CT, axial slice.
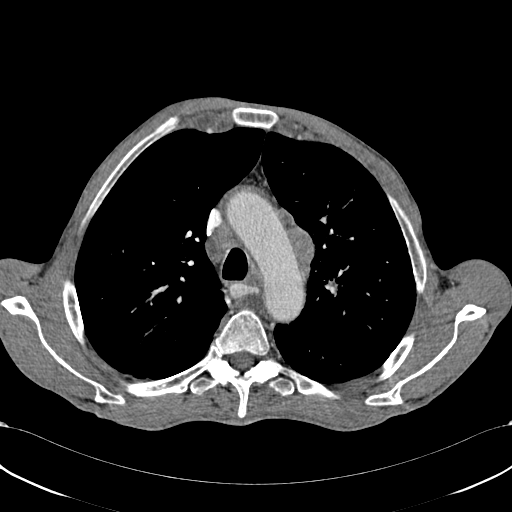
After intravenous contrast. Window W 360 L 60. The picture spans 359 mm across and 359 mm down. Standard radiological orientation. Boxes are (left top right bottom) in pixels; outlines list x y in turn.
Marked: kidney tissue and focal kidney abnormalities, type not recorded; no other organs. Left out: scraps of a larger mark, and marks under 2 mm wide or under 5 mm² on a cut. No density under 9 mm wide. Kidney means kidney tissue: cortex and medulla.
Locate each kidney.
No kidney is on this slice, which lies roughly 23 cm above the level of the kidney.
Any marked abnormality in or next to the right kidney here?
No.
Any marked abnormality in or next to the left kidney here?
No.